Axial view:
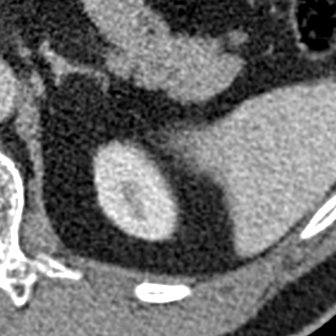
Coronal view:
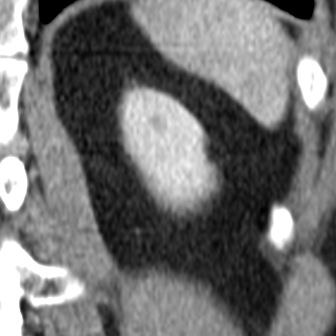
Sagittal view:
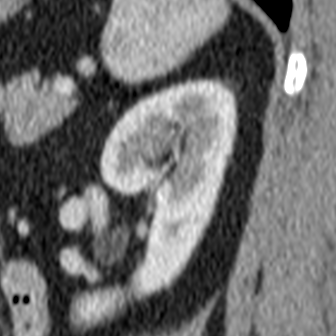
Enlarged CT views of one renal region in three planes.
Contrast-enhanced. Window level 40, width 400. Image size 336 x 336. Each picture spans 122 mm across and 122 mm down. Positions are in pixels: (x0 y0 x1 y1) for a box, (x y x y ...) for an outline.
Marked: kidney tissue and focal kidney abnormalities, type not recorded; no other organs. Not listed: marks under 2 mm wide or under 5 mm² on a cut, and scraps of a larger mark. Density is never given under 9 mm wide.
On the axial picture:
Left kidney tissue: outline (108 141 131 141 135 143 154 162 156 162 162 170 165 175 165 180 177 202 177 226 169 239 142 239 138 236 127 234 111 222 103 212 103 207 98 202 96 187 93 183 93 159 98 149); the slice crosses its upper pole.
The left kidney shows no marked abnormality here.
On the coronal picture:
Left kidney tissue: outline (134 88 160 89 184 105 198 123 205 135 208 153 210 156 210 183 214 190 209 195 197 196 191 204 168 204 165 202 163 197 156 194 153 179 149 175 142 174 133 155 127 148 127 144 122 137 120 129 122 100 129 90).
No abnormality is recorded in the left kidney on this cut.
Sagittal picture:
Left kidney tissue: outline (190 80 217 81 232 91 237 106 236 128 232 143 232 150 219 186 215 204 208 220 207 229 195 250 187 260 184 269 172 281 167 289 153 295 138 295 133 291 123 290 120 292 119 302 108 305 107 314 96 317 84 324 75 318 75 313 80 309 78 300 82 296 96 294 100 288 129 287 134 281 134 274 138 269 139 264 146 256 150 245 150 225 155 210 154 206 151 203 152 195 149 192 123 192 106 180 100 165 100 156 103 149 107 144 109 136 116 124 143 97 149 96 161 89 172 88 178 84 185 84).
The left kidney shows no marked abnormality here.